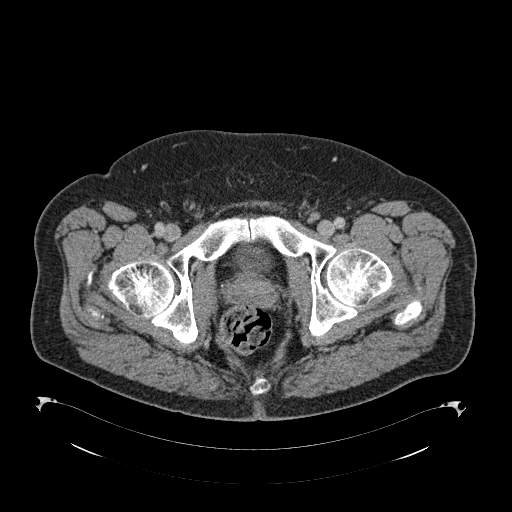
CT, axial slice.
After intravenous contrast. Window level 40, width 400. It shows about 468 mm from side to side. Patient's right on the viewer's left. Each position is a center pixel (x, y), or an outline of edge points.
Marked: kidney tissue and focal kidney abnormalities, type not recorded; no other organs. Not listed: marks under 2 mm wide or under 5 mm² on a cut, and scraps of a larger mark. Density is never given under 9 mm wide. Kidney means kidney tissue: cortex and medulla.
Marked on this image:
No kidney is on this slice, which lies about 22 cm below the level of the kidneys.